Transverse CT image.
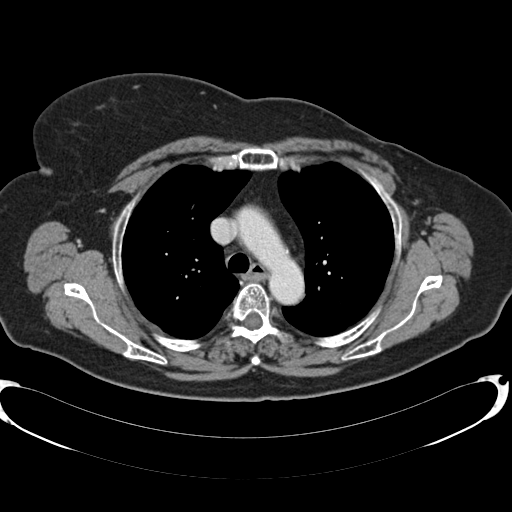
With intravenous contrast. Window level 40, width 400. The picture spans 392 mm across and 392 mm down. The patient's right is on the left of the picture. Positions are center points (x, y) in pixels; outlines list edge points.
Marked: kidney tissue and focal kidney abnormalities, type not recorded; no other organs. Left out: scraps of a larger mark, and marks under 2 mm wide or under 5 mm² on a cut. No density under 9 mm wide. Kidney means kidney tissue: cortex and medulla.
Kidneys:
No kidney is on this slice, which lies about 17 cm above the level of the kidneys.